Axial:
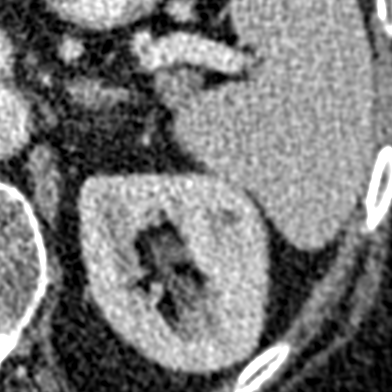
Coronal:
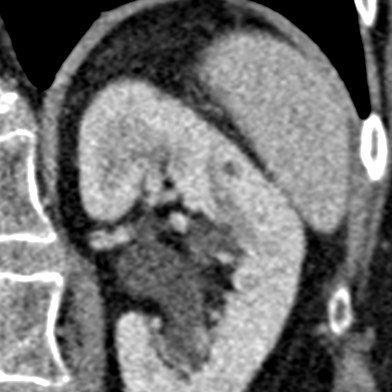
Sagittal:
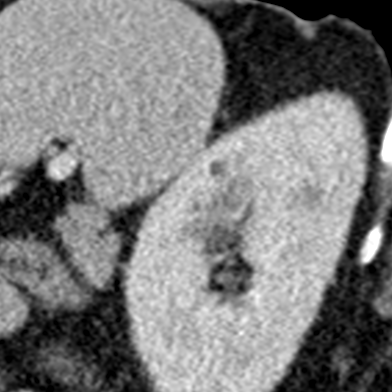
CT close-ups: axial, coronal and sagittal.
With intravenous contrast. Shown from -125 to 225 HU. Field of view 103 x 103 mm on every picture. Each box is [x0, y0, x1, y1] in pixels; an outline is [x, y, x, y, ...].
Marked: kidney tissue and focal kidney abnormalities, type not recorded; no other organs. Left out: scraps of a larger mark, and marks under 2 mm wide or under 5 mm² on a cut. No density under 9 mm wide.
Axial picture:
Left kidney tissue: [75, 169, 272, 376].
[{"finding": "lesion", "kidney": "left", "site": "anterolateral part", "size": "5 x 4 mm", "location": "[221, 207, 242, 227]"}]
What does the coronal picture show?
Left kidney [73, 74, 310, 391] (cut off by the picture's edge).
[{"finding": "lesion", "kidney": "left", "notes": "under 5 mm on this cut", "location": "[221, 159, 241, 179]"}]
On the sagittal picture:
Left kidney tissue: [119, 87, 371, 391].
[{"finding": "lesion", "kidney": "left", "notes": "smaller than 5 mm in this plane", "location": "[208, 160, 226, 178]"}]
The lesion at [221, 207, 242, 227] (axial), [221, 159, 241, 179] (coronal) and [208, 160, 226, 178] (sagittal) is one and the same: left kidney, anterolateral part, at the junction of the interpolar region and upper pole, 4 x 4 x 4 mm (transverse x AP x craniocaudal).